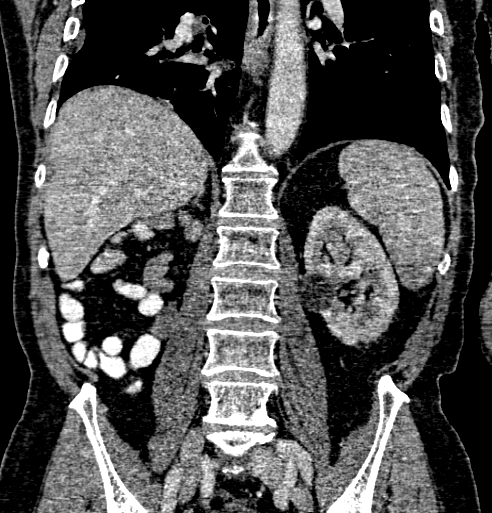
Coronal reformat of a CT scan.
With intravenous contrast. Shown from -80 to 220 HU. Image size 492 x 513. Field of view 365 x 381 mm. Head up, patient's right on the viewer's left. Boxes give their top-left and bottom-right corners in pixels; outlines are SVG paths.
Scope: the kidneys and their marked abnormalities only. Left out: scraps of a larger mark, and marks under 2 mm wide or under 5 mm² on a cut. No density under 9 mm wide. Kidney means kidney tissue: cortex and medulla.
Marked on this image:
The right kidney is not seen on this cut. Left kidney tissue: outline M327 207L341 208L345 212L349 213L354 217L368 230L382 248L395 275L397 288L399 291L398 308L389 326L382 336L368 344L347 345L340 341L333 335L325 320L317 312L329 307L334 302L335 289L327 278L318 274L307 273L305 262V247L308 231L314 216L317 212Z.
- The left kidney has a focal lesion of 30 by 27 mm, medial interpolar region, outline M307 273L320 274L327 277L331 281L335 288V301L330 307L322 311H315L313 309H308L304 307L298 301V294L296 287L301 278Z; about -20 HU inside, darker than the nearby kidney tissue (about 65 HU).